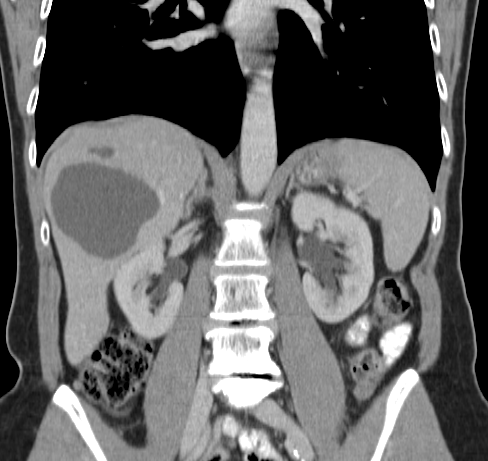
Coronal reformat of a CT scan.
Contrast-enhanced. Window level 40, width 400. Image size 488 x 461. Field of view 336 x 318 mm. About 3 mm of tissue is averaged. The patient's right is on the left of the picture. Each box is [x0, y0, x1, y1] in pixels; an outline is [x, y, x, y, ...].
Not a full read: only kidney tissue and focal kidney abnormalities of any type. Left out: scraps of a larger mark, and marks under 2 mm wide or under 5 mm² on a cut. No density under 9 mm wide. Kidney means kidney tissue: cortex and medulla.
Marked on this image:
Right kidney [112, 241, 185, 341]. The left renal parenchyma is at [289, 191, 376, 325].
No focal abnormality is recorded in either kidney on this cut.